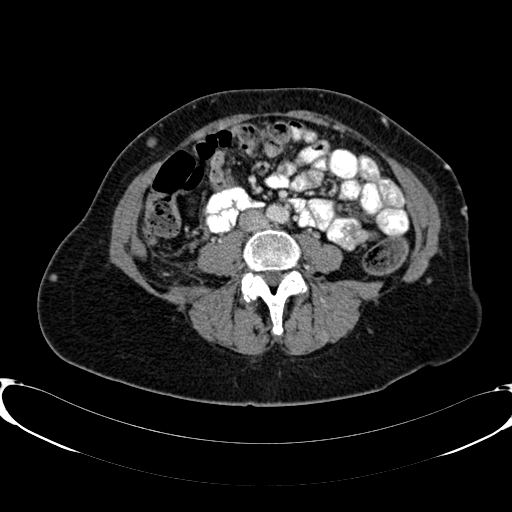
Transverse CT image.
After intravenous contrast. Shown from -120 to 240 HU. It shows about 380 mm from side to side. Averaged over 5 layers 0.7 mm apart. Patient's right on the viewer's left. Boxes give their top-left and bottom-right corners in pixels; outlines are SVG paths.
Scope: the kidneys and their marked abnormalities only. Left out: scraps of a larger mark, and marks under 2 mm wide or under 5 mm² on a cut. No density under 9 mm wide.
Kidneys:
This slice is less than 3 cm below the level of the kidneys and shows no kidney.